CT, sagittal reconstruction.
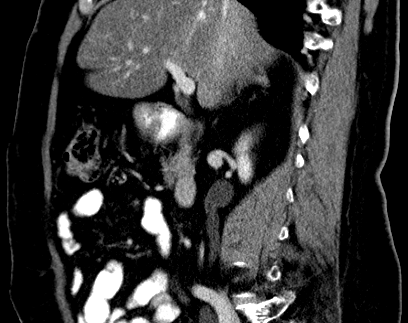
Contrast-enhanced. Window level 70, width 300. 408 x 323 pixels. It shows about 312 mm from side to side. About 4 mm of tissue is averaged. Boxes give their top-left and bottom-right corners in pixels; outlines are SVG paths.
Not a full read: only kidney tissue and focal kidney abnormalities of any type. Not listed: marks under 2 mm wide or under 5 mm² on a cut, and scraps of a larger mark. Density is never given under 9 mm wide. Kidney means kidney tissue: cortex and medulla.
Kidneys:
Right kidney x1=234 y1=130 x2=256 y2=184.
No focal abnormality is marked in the right kidney on this image.